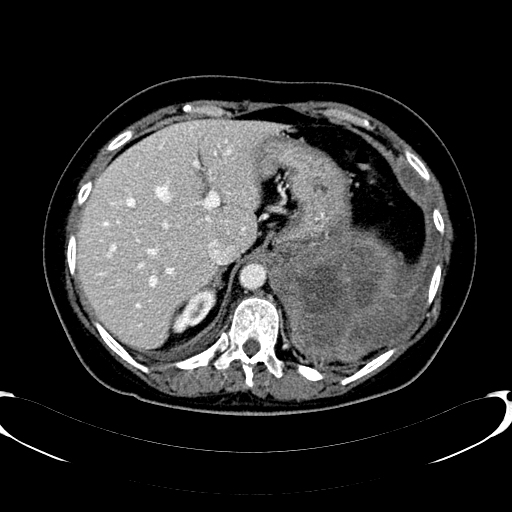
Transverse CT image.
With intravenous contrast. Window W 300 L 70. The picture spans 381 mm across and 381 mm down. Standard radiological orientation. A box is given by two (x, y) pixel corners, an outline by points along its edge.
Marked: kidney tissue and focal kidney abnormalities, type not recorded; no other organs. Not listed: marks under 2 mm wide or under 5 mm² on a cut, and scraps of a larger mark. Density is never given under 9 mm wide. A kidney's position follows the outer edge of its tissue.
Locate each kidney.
Right kidney tissue: outline (207, 290) (213, 290) (216, 301) (213, 308) (208, 313) (203, 321) (196, 326) (188, 326) (184, 331) (181, 332) (175, 331) (174, 322) (181, 311) (195, 296); the slice crosses its upper pole. No left kidney on this image.
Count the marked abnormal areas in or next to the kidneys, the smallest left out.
None.
No focal abnormality is marked in the right kidney on this image.